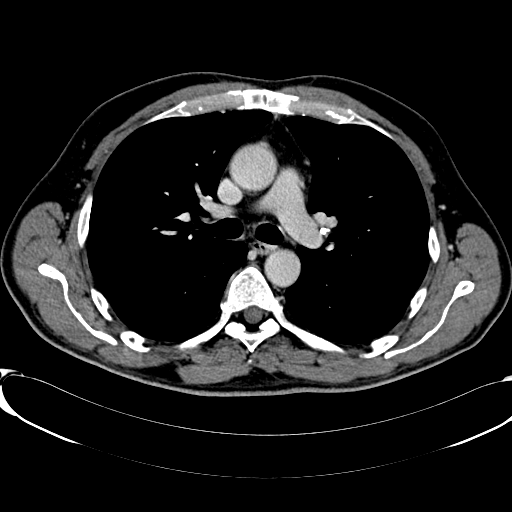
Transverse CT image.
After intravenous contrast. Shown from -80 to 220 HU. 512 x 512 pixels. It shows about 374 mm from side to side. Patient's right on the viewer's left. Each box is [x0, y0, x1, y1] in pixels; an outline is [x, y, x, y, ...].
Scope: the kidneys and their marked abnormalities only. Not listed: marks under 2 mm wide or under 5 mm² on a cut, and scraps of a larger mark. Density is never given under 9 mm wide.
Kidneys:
This slice is about 15 cm above the level of the kidneys and shows no kidney.